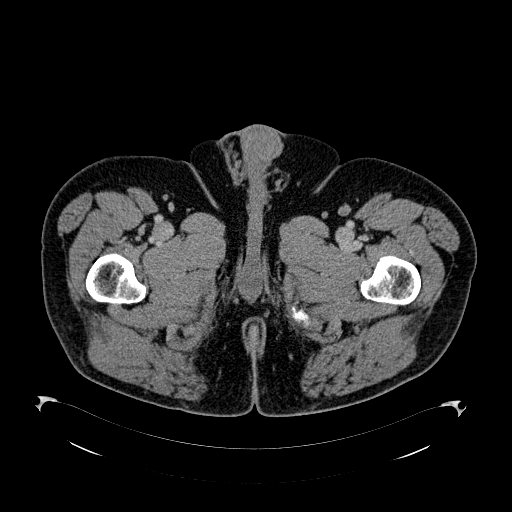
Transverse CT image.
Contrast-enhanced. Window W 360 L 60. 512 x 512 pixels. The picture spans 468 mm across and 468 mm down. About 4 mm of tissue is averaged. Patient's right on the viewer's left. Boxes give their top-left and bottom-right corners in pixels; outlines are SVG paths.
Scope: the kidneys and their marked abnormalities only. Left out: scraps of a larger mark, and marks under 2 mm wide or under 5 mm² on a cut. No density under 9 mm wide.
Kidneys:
This slice is roughly 29 cm below the level of the kidneys and shows no kidney.